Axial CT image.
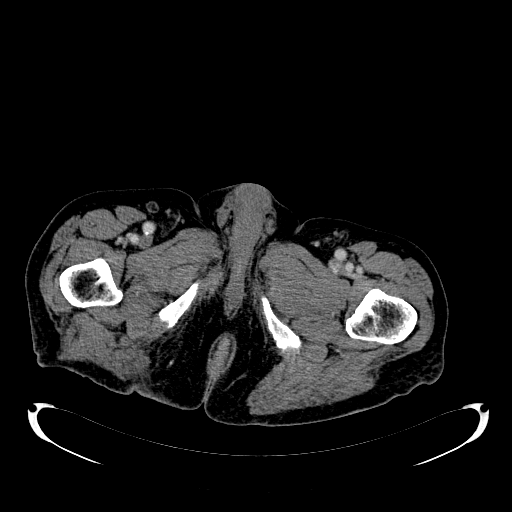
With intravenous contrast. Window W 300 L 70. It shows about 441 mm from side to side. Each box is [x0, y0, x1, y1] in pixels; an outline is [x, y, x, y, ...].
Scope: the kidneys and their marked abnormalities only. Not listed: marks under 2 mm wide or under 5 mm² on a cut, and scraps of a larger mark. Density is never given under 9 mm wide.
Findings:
The slice lies below the level of the kidneys, by about 20 cm; no kidney tissue is cut.